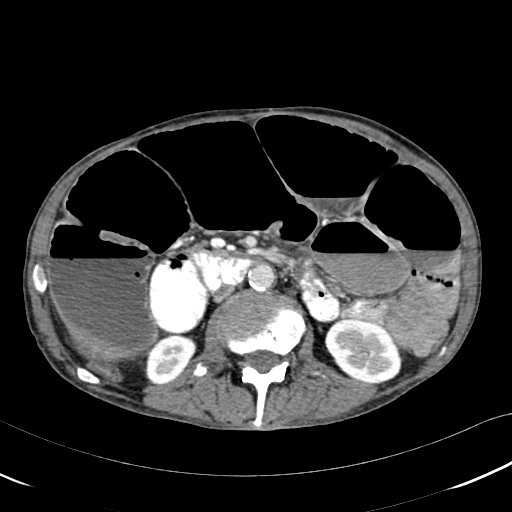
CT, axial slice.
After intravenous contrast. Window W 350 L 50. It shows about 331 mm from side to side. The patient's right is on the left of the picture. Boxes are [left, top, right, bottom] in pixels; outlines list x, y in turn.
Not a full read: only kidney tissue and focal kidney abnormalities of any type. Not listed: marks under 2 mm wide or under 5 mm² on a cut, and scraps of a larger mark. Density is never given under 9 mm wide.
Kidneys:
Right kidney tissue: [146, 335, 198, 386], cut through its lower pole. Left kidney [324, 319, 403, 384], cut through its lower pole.
No focal abnormality is marked in either kidney on this image.